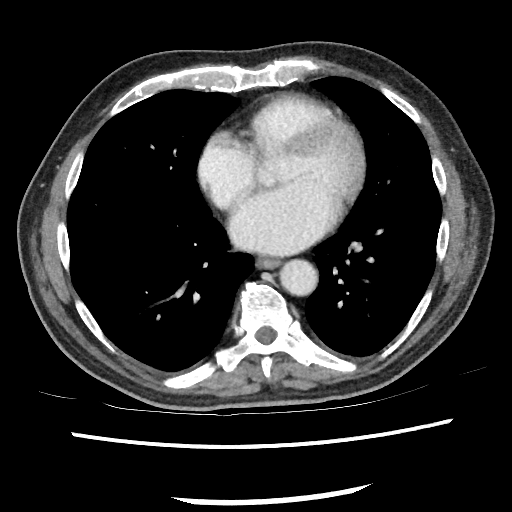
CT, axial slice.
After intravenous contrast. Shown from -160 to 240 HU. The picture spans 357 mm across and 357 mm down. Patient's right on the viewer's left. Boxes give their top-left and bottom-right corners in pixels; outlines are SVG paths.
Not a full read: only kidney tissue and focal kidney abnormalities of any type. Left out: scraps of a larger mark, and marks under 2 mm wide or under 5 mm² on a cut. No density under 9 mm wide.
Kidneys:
No kidney is on this slice, which lies roughly 9 cm above the level of the kidneys.